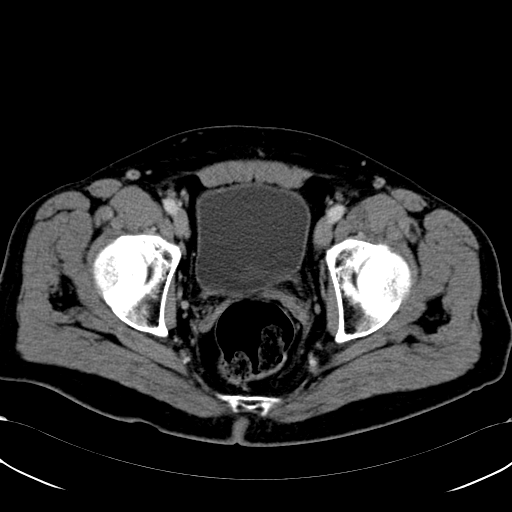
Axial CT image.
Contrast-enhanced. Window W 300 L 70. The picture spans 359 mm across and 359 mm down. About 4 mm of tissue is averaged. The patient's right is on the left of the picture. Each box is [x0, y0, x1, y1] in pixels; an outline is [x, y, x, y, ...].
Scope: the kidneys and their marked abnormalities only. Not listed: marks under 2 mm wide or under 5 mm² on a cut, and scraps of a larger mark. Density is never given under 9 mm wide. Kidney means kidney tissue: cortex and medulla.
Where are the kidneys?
This slice is roughly 14 cm below the level of the kidneys and shows no kidney.
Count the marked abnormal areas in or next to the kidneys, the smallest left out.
None.